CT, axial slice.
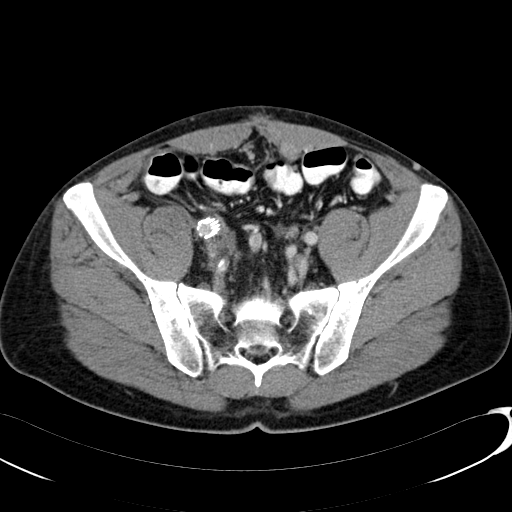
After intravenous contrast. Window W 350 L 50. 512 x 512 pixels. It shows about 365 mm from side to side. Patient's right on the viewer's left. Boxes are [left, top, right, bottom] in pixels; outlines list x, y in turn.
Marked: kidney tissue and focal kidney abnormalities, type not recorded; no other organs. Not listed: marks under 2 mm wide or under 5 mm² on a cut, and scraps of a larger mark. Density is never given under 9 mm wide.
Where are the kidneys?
This slice is about 11 cm below the level of the kidneys and shows no kidney.
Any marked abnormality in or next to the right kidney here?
No.
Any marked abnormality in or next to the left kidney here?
No.